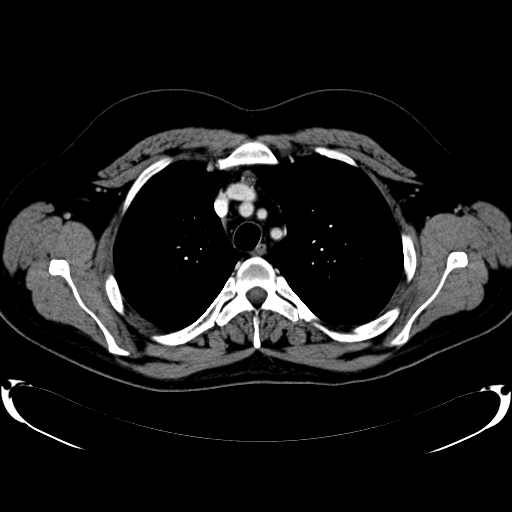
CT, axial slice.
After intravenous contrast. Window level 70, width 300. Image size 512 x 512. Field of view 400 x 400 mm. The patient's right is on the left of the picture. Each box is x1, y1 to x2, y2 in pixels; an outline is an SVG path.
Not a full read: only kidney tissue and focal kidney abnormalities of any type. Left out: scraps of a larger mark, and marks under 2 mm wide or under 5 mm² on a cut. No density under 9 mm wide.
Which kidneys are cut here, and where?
The slice lies above the level of the kidneys, by about 22 cm; no kidney tissue is cut.
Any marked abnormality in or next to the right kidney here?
No.
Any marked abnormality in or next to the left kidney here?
No.